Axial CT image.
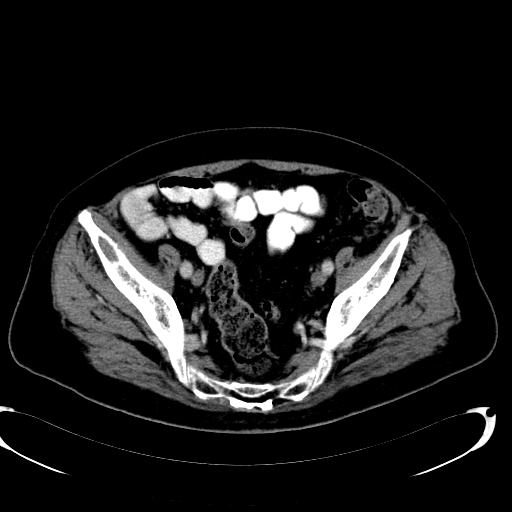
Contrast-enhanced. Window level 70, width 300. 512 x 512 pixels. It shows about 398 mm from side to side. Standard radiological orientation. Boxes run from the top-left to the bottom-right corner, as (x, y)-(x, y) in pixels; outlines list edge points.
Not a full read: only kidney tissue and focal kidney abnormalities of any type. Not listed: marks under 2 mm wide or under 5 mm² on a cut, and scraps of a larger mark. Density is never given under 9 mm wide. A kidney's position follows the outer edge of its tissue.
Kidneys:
No kidney is on this slice, which lies roughly 13 cm below the level of the kidneys.